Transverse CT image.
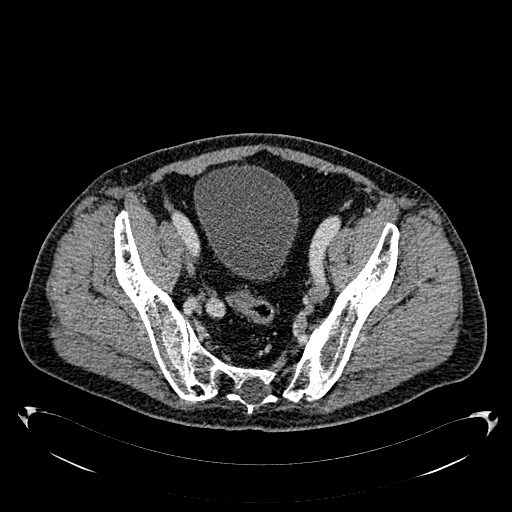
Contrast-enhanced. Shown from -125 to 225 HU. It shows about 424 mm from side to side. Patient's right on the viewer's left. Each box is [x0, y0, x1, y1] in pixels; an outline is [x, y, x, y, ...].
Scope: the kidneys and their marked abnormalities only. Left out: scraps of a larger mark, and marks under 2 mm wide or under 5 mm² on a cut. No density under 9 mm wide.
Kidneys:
No kidney is on this slice, which lies about 12 cm below the level of the kidney.